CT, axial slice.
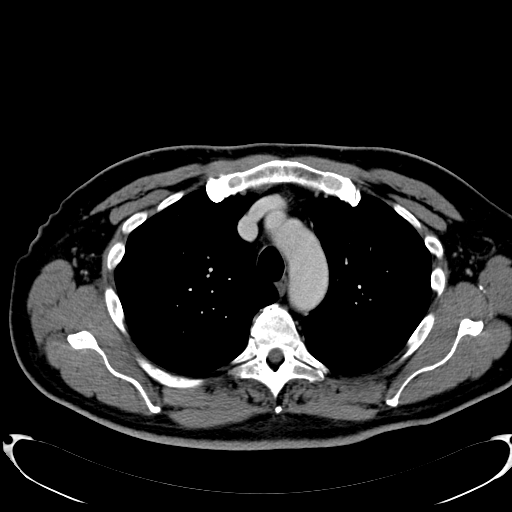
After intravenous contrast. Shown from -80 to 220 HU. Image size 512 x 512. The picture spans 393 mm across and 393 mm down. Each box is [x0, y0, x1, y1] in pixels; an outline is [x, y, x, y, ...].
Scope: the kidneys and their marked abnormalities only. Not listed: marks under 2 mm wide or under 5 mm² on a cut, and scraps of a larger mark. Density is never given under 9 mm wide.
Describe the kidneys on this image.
This slice is about 23 cm above the level of the kidneys and shows no kidney.